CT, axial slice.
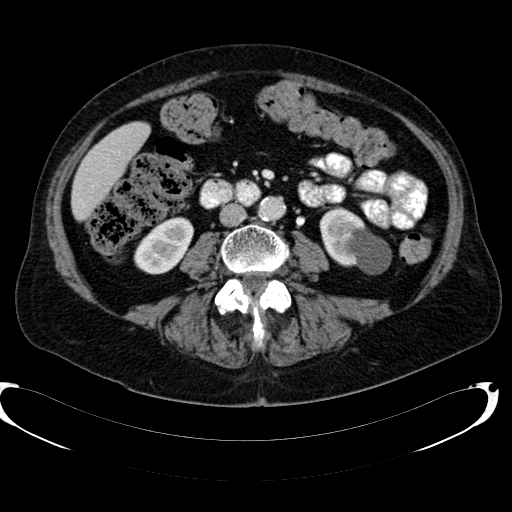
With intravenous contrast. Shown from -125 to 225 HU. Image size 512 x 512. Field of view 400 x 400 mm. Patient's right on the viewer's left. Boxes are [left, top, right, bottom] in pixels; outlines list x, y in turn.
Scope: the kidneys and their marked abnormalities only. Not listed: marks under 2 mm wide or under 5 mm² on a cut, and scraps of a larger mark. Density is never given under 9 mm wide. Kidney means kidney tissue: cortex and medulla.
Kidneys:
The right renal parenchyma is at [134, 216, 195, 277]; the slice crosses its lower pole. Left kidney tissue: outline [335, 209, 344, 209, 352, 212, 354, 215, 360, 218, 362, 222, 365, 224, 364, 228, 356, 228, 351, 233, 352, 238, 348, 244, 348, 254, 354, 255, 356, 258, 356, 265, 339, 264, 326, 251, 323, 237, 321, 236, 320, 221, 326, 212], cut through its lower pole.
4.0 x 2.9 cm focal lesion of the left kidney, posterolateral part, outline [355, 228, 366, 228, 374, 236, 382, 239, 387, 243, 391, 250, 391, 264, 389, 268, 377, 274, 366, 274, 356, 265, 356, 259, 354, 256, 348, 255, 348, 243, 352, 237, 351, 232]; mean about 10 HU, near water density.
The right kidney shows no marked focal lesion here.